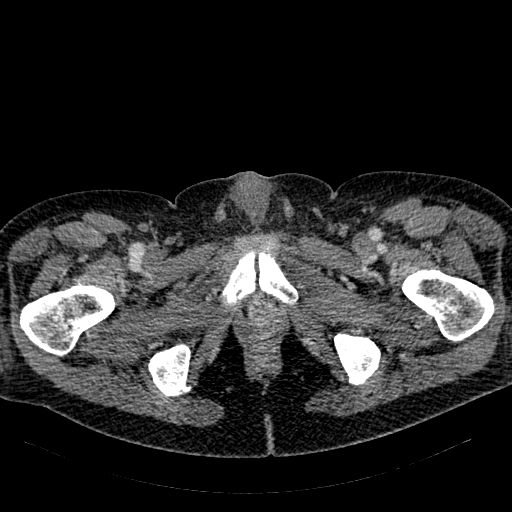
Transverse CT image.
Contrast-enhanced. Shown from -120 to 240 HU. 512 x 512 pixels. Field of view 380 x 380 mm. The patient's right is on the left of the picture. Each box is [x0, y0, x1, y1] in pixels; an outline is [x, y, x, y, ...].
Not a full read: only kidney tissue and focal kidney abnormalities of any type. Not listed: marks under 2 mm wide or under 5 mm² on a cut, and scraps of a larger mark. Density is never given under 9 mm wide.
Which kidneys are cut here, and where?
This slice is about 21 cm below the level of the kidneys and shows no kidney.
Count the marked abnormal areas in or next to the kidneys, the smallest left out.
None.